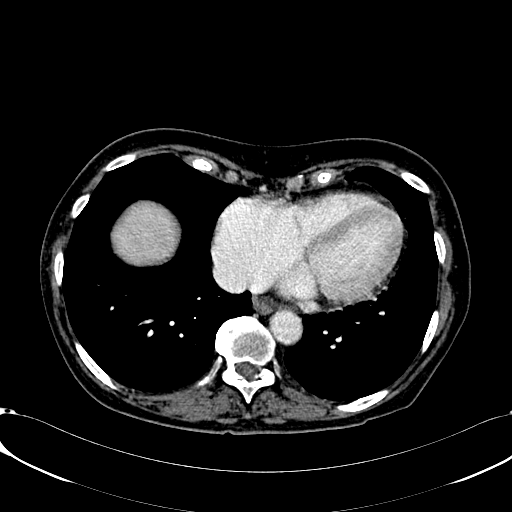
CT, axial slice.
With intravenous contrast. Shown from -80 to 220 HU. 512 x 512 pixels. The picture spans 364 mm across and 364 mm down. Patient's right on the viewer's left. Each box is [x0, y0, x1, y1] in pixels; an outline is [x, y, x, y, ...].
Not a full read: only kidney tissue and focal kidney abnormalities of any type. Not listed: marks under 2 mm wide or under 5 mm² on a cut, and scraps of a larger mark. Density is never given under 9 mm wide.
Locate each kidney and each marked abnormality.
The slice lies above the level of the kidneys, by roughly 9 cm; no kidney tissue is cut.